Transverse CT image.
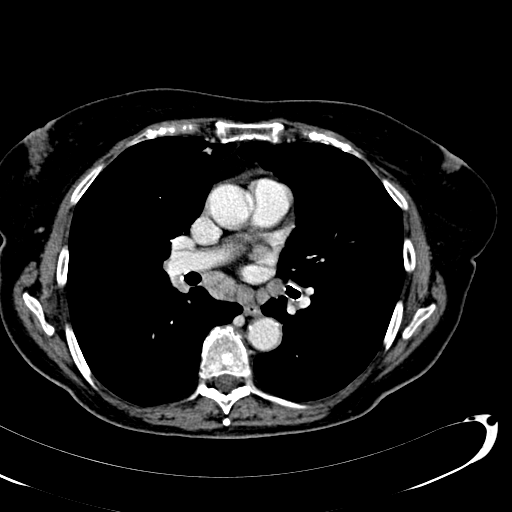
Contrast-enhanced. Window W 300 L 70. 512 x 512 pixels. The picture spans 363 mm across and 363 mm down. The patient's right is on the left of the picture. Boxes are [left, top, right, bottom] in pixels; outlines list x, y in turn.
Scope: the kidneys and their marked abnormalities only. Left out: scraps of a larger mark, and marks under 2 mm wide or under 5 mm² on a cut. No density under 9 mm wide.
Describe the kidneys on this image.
The slice lies above the level of the kidneys, by roughly 13 cm; no kidney tissue is cut.